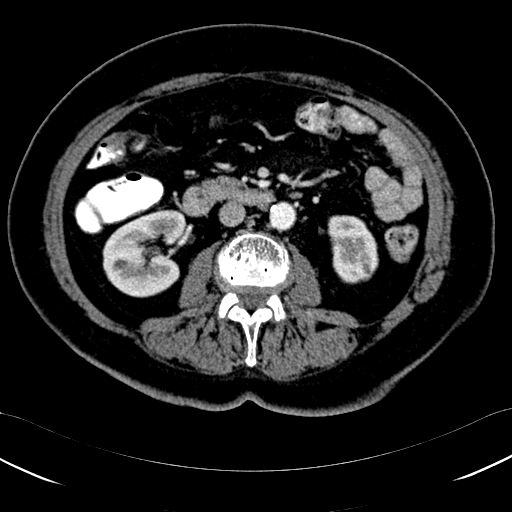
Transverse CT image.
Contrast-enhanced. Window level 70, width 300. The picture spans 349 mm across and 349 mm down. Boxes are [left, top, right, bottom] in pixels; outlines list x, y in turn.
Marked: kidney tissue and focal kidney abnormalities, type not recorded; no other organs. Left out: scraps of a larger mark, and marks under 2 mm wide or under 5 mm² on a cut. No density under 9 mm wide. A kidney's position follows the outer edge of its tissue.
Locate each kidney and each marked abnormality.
Right kidney [101, 208, 187, 298]. Left kidney [327, 214, 379, 285].
The right kidney has a focal abnormality of 9 by 6 mm, lateral part, at [113, 258, 128, 269]. Left renal focal abnormality, at [363, 263, 371, 274]; seen only at its margin on this cut.